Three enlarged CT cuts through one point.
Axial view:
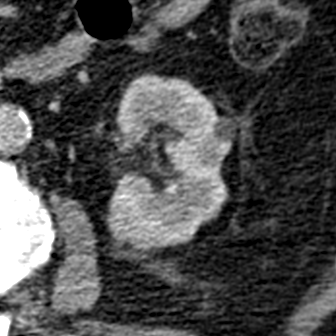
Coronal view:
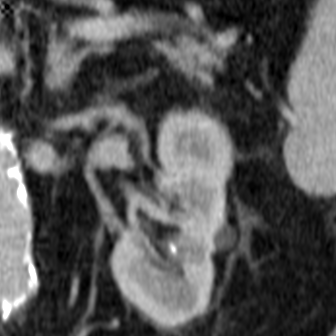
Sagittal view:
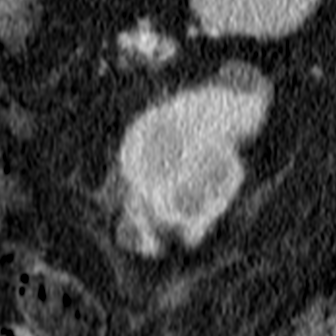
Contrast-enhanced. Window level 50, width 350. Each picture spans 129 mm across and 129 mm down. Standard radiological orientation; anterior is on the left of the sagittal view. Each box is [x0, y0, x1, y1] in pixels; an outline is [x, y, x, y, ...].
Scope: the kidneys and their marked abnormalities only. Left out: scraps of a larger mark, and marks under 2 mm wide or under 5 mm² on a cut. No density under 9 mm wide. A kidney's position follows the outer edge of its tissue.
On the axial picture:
Left kidney tissue: [104, 72, 234, 253].
| Finding and side | Description | Size on this cut | Attenuation | Position |
|---|---|---|---|---|
| lesion, left kidney | anterolateral part | 8 x 8 mm | - | [212, 118, 237, 141] |
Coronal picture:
Left kidney tissue: outline [178, 111, 200, 111, 218, 119, 232, 145, 232, 151, 229, 157, 229, 178, 226, 190, 227, 219, 214, 235, 217, 243, 217, 251, 213, 257, 214, 281, 206, 312, 180, 326, 174, 328, 163, 328, 147, 318, 120, 292, 112, 275, 112, 255, 113, 248, 123, 233, 138, 233, 147, 241, 149, 250, 156, 264, 162, 270, 174, 271, 179, 267, 180, 238, 182, 233, 181, 207, 176, 201, 168, 201, 156, 191, 157, 179, 161, 169, 157, 148, 159, 129, 164, 118].
| Finding and side | Description | Size on this cut | Attenuation | Position |
|---|---|---|---|---|
| lesion, left kidney | lateral part | 10 x 8 mm | - | [212, 222, 238, 253] |
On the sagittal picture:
Left kidney tissue: outline [252, 64, 257, 65, 260, 69, 266, 89, 265, 93, 268, 99, 268, 106, 266, 108, 265, 121, 263, 125, 252, 131, 239, 145, 243, 177, 236, 197, 230, 207, 219, 219, 212, 231, 198, 243, 190, 246, 179, 232, 163, 231, 159, 234, 160, 250, 155, 255, 145, 254, 139, 248, 139, 234, 135, 228, 124, 219, 126, 203, 124, 186, 124, 158, 122, 146, 131, 124, 142, 112, 162, 105, 183, 90, 211, 86, 217, 82, 223, 84, 236, 95, 252, 95, 255, 93, 257, 85, 256, 79, 250, 66].
| Finding and side | Description | Size on this cut | Attenuation | Position |
|---|---|---|---|---|
| lesion, left kidney | anterior lower pole | 11 x 8 mm | - | [116, 222, 141, 254] |
| lesion, left kidney | upper pole | 17 x 13 mm | - | [216, 58, 259, 98] |
The lesion at [212, 118, 237, 141] (axial), [212, 222, 238, 253] (coronal) and [116, 222, 141, 254] (sagittal) is one and the same: left kidney, anterolateral lower pole, transverse 8 mm, AP 8 mm, craniocaudal 11 mm.